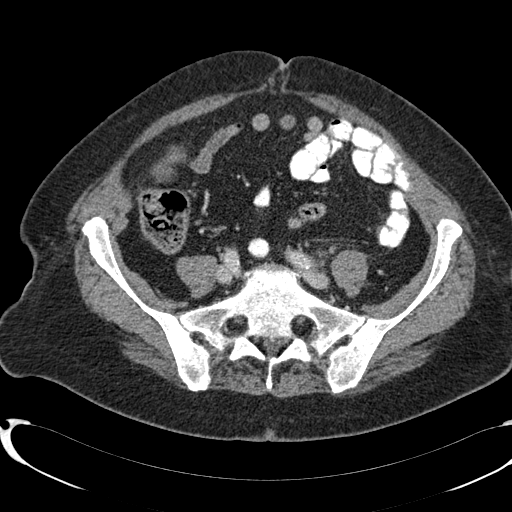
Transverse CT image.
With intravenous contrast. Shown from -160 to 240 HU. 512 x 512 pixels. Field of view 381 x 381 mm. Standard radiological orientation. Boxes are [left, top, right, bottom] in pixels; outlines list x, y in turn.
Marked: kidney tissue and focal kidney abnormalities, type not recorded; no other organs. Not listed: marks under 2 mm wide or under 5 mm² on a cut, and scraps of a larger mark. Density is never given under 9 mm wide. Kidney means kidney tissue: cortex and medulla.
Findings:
No kidney is on this slice, which lies roughly 5 cm below the level of the kidneys.